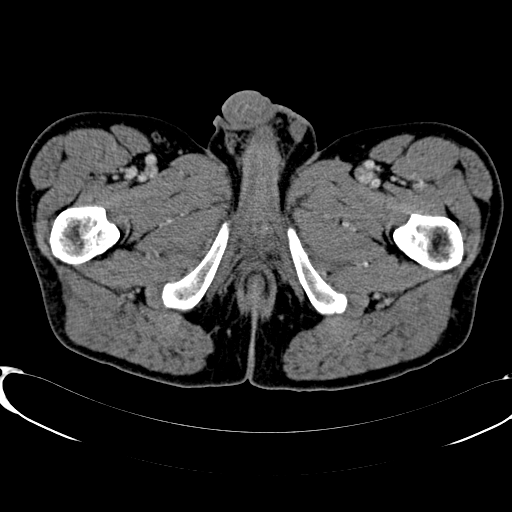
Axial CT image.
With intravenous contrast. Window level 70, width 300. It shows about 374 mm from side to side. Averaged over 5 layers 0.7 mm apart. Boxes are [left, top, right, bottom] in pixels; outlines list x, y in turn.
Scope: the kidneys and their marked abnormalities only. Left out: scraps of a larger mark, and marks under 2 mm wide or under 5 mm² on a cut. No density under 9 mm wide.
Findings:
No kidney is on this slice, which lies roughly 25 cm below the level of the kidneys.